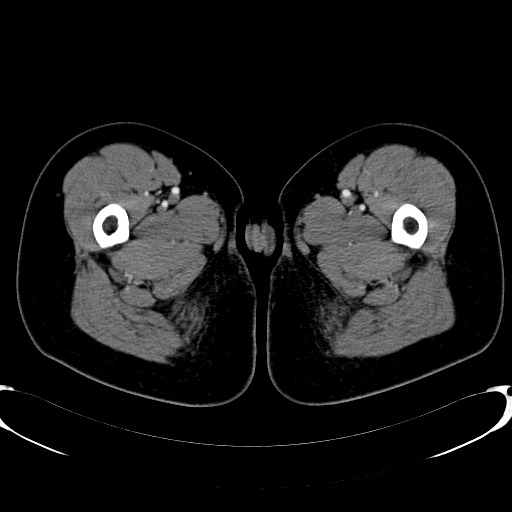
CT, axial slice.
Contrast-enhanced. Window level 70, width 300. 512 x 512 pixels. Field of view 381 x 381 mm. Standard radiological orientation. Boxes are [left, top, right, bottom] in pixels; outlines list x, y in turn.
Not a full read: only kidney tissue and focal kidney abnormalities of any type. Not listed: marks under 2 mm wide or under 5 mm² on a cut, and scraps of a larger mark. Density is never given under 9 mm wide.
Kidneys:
No kidney is on this slice, which lies about 23 cm below the level of the kidneys.